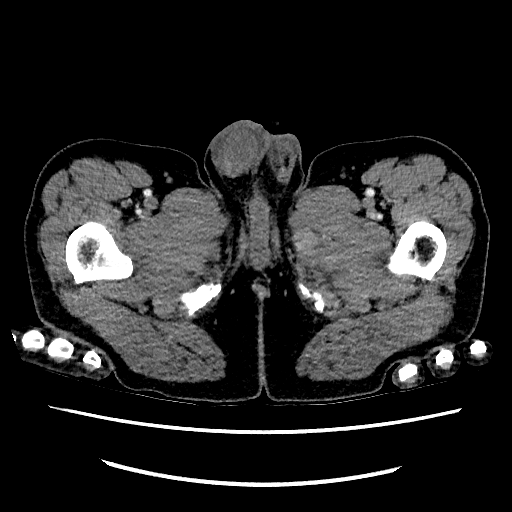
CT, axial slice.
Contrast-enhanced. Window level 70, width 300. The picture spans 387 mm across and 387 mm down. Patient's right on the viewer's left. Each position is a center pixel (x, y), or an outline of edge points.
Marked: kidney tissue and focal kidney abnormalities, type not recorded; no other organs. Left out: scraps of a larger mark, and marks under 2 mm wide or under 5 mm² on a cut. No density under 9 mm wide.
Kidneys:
The slice lies below the level of the kidney, by about 25 cm; no kidney tissue is cut.